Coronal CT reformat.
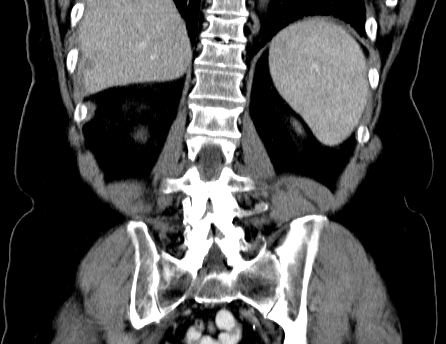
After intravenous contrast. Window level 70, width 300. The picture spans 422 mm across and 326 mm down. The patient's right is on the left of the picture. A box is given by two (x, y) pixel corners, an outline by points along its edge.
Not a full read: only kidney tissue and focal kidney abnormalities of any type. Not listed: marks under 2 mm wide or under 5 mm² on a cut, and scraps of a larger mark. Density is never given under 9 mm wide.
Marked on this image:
On the right, this cut meets only the lesion; it joins the kidney tissue on other slices. No left kidney on this image.
Lesion of the right kidney, 15 by 14 mm, at (133, 127)-(149, 145).